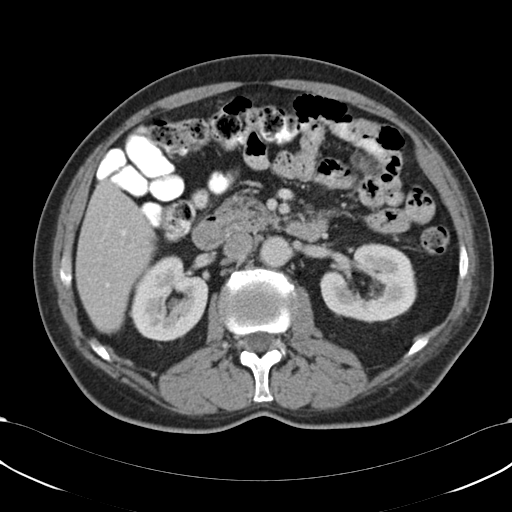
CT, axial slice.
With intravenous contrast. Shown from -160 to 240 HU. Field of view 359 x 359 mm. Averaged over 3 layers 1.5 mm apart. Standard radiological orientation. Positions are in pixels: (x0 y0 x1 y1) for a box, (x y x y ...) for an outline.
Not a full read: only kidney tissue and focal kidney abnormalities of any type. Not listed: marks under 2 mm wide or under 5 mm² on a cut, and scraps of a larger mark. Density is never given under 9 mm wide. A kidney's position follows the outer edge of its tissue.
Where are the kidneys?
The right renal parenchyma is at (131 255 210 343). Left kidney tissue: (319 243 418 324).
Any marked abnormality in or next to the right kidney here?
No. The right kidney shows no marked focal abnormality here.
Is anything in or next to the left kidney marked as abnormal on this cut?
No. No focal abnormality is recorded in the left kidney on this cut.